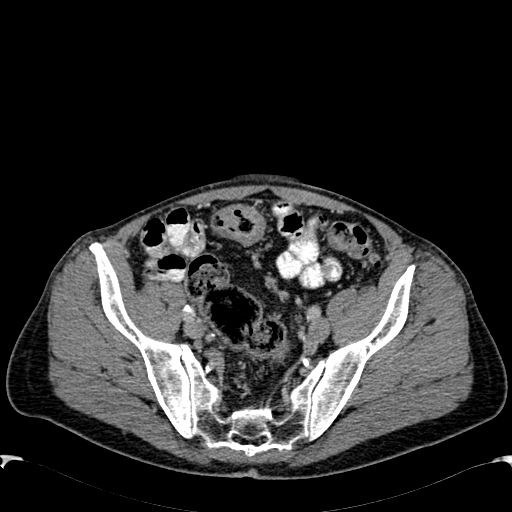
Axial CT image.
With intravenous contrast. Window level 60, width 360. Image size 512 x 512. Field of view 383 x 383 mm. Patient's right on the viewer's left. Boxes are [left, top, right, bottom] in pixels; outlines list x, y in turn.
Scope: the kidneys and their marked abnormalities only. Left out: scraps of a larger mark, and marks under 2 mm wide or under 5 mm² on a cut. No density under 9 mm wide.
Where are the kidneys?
No kidney is on this slice, which lies roughly 10 cm below the level of the kidneys.
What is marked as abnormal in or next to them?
None.